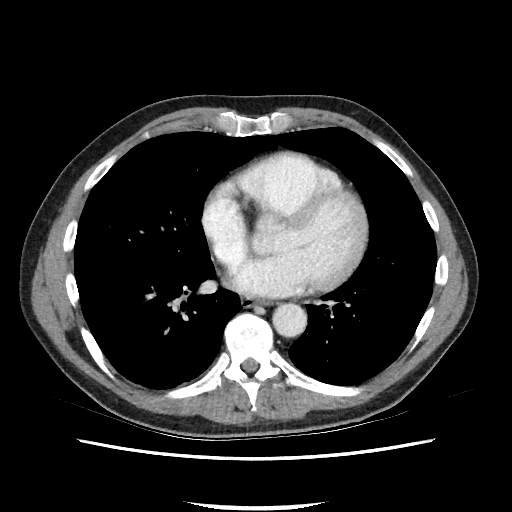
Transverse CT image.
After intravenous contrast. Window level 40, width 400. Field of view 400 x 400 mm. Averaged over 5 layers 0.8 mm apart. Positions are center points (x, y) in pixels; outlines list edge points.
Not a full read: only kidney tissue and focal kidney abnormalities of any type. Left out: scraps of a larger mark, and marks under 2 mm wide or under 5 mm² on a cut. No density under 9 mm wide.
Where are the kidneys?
The slice lies above the level of the kidneys, by roughly 10 cm; no kidney tissue is cut.
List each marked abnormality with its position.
None.